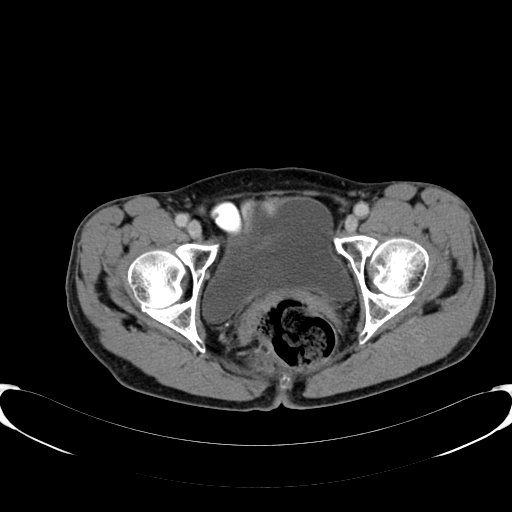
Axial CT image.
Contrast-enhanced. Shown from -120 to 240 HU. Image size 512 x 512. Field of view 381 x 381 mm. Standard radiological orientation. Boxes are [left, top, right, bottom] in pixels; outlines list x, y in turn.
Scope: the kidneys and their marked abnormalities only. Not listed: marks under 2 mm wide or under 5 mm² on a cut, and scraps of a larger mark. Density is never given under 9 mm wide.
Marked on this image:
The slice lies below the level of the kidneys, by about 13 cm; no kidney tissue is cut.